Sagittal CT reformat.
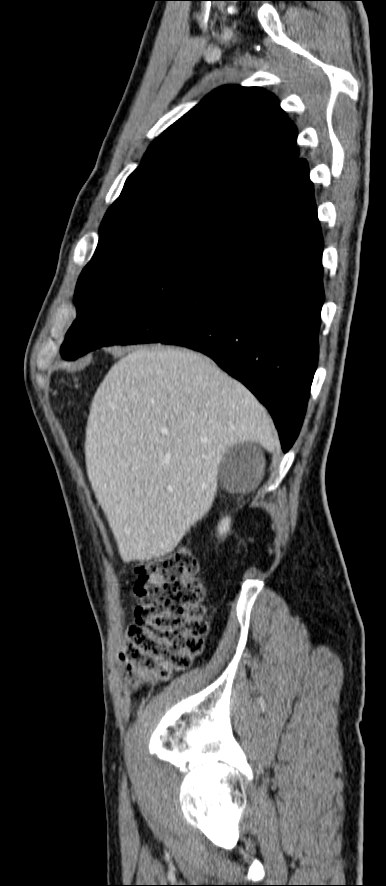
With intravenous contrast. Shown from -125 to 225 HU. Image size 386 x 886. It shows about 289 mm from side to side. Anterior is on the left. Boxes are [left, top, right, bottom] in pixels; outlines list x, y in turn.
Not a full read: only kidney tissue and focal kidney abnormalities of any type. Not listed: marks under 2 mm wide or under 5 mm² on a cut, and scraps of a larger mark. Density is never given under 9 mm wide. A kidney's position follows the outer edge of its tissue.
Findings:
Right kidney tissue: [217, 516, 233, 535].
- The right kidney has a focal lesion of 44 by 35 mm, upper pole, outline [245, 441, 257, 441, 265, 447, 261, 453, 265, 459, 264, 473, 262, 479, 254, 489, 246, 493, 239, 493, 237, 491, 228, 491, 220, 485, 216, 478, 218, 476, 220, 462, 230, 447, 238, 442, 243, 443]; average density 35 HU.